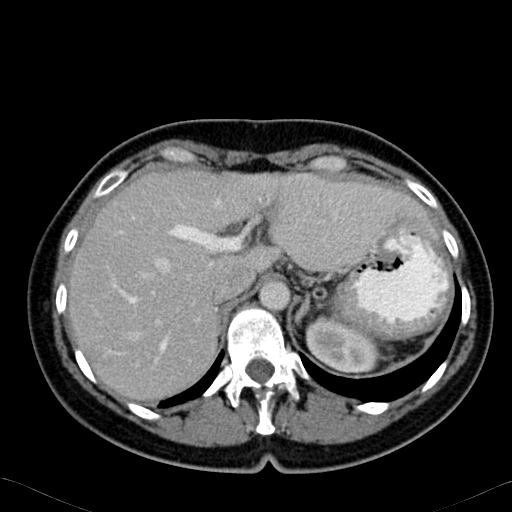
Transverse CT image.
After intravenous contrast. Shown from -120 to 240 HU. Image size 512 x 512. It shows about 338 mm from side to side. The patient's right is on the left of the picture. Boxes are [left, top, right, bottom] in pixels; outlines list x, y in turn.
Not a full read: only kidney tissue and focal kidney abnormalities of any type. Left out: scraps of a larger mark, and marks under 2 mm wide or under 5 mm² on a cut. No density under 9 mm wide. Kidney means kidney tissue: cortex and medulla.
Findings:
No right kidney on this image. Left kidney tissue: outline [318, 321, 337, 322, 362, 334, 372, 341, 378, 353, 375, 367, 368, 372, 344, 372, 319, 361, 310, 351, 307, 340, 308, 327, 311, 324], at the level of its upper pole.
The left kidney shows no marked focal abnormality here.